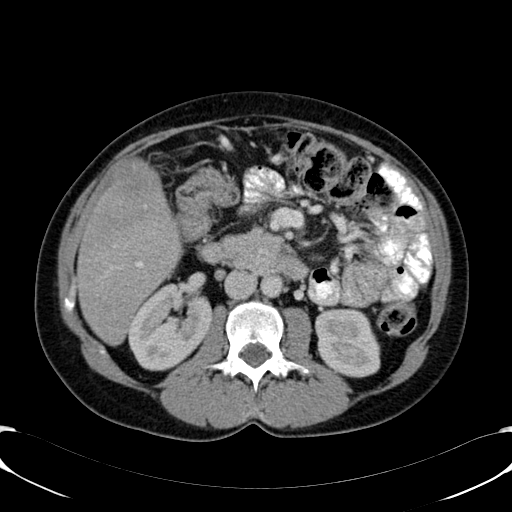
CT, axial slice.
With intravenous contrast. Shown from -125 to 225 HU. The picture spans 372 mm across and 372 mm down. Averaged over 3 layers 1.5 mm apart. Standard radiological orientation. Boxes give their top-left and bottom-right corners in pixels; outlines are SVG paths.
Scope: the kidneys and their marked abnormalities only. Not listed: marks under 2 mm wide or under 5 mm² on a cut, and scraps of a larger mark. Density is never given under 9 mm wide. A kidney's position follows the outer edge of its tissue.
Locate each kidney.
Right kidney tissue: x1=127 y1=283 x2=214 y2=372; the slice crosses its mid portion. The left renal parenchyma is at x1=312 y1=308 x2=383 y2=379; the slice crosses its lower pole.
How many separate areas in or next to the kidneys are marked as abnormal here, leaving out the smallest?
None.
No focal abnormality is marked in either kidney on this image.